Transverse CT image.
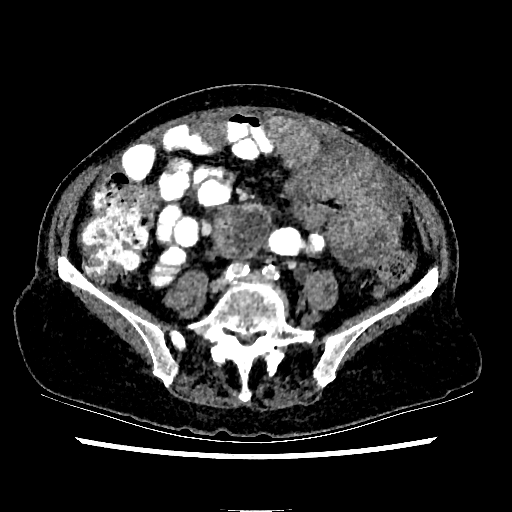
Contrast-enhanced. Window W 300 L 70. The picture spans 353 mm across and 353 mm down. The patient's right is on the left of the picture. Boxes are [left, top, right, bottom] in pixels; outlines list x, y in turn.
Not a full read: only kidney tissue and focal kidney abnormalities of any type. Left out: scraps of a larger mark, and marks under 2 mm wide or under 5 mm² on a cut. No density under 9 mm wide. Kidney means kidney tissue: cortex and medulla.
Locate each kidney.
This slice is about 3 cm below the level of the kidneys and shows no kidney.
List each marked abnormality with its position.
None.